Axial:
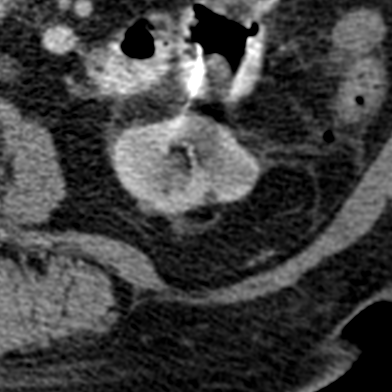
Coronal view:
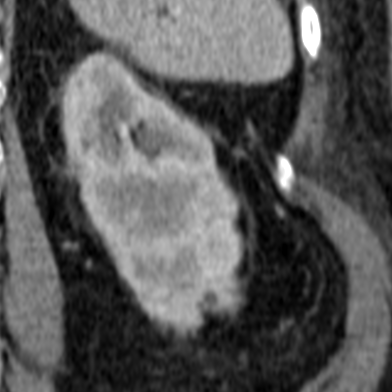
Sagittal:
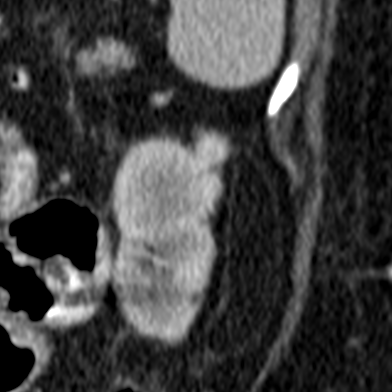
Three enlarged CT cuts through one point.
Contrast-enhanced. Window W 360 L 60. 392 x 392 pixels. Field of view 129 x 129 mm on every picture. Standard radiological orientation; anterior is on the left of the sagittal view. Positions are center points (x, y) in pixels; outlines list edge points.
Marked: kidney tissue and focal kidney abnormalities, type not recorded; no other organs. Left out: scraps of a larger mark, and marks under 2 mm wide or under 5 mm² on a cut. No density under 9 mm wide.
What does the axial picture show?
Left kidney tissue: outline (185, 112) (197, 115) (190, 125) (190, 129) (187, 133) (187, 136) (194, 143) (205, 143) (217, 131) (218, 126) (228, 129) (230, 133) (236, 136) (239, 144) (261, 164) (261, 174) (256, 177) (256, 182) (249, 193) (240, 200) (220, 202) (216, 191) (209, 190) (205, 193) (204, 202) (199, 205) (197, 209) (184, 214) (163, 214) (161, 212) (154, 212) (148, 209) (148, 207) (136, 197) (130, 195) (124, 187) (121, 182) (121, 177) (117, 175) (114, 170) (114, 164) (111, 159) (111, 142) (114, 136) (119, 136) (124, 133) (126, 129) (134, 126) (149, 126) (164, 121) (171, 121) (174, 116), cut through its lower pole.
- 1.1 x 0.9 cm focal abnormality of the left kidney, anterolateral part, at center (202, 129).
- Focal abnormality of the left kidney, posterolateral part, 0.5 x 0.5 cm, at center (211, 197).
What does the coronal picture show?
Left kidney tissue: outline (94, 50) (109, 51) (118, 59) (122, 60) (128, 68) (133, 70) (142, 86) (146, 87) (156, 96) (166, 97) (182, 114) (189, 116) (194, 123) (199, 124) (202, 129) (210, 135) (217, 165) (238, 198) (239, 231) (244, 243) (244, 254) (239, 272) (241, 299) (235, 310) (220, 311) (218, 310) (220, 305) (219, 296) (210, 291) (207, 292) (204, 296) (204, 300) (199, 304) (207, 308) (207, 311) (202, 318) (198, 330) (193, 334) (178, 334) (157, 323) (138, 304) (132, 291) (126, 285) (120, 272) (116, 268) (111, 254) (89, 221) (84, 202) (79, 195) (76, 177) (82, 167) (80, 165) (70, 164) (66, 158) (65, 140) (62, 128) (62, 96) (65, 80) (73, 70) (77, 61).
Left renal focal abnormality, at center (75, 169); only its edge is cut here.
Focal abnormality of the left kidney, lateral lower pole, 0.8 x 0.6 cm, at center (209, 298).
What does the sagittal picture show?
Left kidney tissue: outline (208, 131) (222, 133) (229, 142) (228, 156) (221, 172) (221, 195) (218, 199) (213, 216) (213, 268) (208, 286) (203, 291) (196, 291) (188, 296) (190, 303) (199, 309) (195, 323) (184, 341) (179, 344) (157, 344) (139, 334) (127, 321) (124, 312) (124, 303) (129, 303) (133, 306) (138, 306) (140, 304) (136, 296) (136, 291) (129, 285) (119, 285) (114, 281) (116, 262) (119, 257) (122, 242) (121, 231) (117, 226) (112, 205) (114, 177) (126, 151) (139, 141) (154, 137) (169, 137) (186, 145) (189, 145) (202, 133).
Focal abnormality of the left kidney, anterior lower pole, 1.0 x 0.6 cm, at center (128, 295).
Focal abnormality of the left kidney, posterior lower pole, 0.6 x 0.6 cm, at center (196, 299).
Axial center (211, 197), coronal center (209, 298) and sagittal center (196, 299) show the same focal abnormality: left kidney, posterolateral lower pole, 7 x 6 x 6 mm (transverse x AP x craniocaudal).